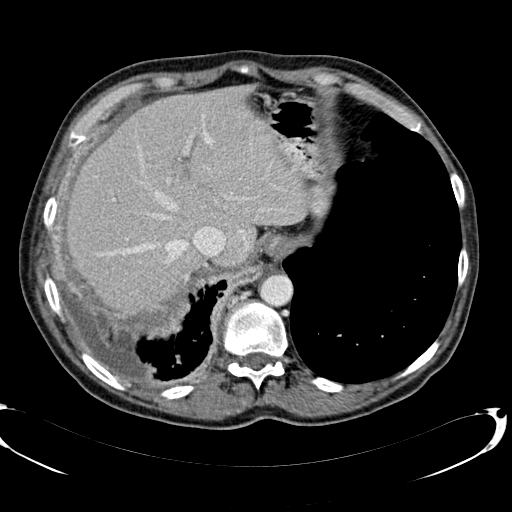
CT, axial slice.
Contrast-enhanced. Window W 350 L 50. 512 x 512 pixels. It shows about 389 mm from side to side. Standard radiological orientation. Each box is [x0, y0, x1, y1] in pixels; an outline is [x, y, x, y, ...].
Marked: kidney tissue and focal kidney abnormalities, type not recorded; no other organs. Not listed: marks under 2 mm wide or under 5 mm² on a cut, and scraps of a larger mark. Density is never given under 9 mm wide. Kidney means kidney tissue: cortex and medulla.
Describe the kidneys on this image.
The slice lies above the level of the kidney, by roughly 3 cm; no kidney tissue is cut.